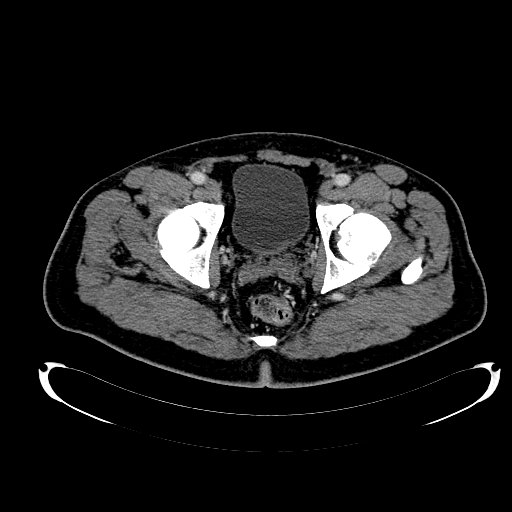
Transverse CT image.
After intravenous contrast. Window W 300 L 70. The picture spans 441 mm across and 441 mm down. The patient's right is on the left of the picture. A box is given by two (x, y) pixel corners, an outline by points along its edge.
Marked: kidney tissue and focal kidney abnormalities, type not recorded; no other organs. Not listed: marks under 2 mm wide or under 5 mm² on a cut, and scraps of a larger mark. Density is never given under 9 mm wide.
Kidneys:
This slice is roughly 15 cm below the level of the kidneys and shows no kidney.